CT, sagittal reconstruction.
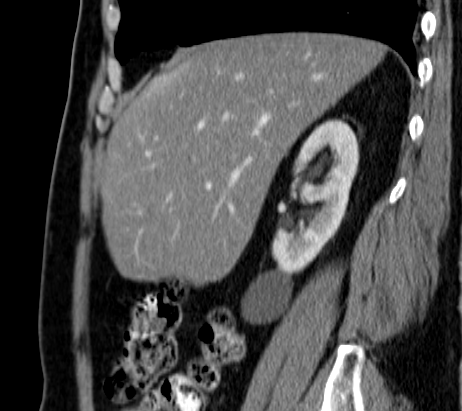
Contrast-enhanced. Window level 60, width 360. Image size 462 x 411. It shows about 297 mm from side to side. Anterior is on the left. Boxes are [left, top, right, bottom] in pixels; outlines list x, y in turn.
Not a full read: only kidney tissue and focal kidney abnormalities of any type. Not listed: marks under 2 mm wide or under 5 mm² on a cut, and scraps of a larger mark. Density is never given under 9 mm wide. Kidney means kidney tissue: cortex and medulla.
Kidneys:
The right renal parenchyma is at [272, 115, 361, 275].
[{"finding": "focal abnormality", "kidney": "right", "site": "lower pole", "size": "4.2 x 2.8 cm", "density": "attenuation near 15 HU, close to water in density", "location": "[240, 269, 294, 326]"}]